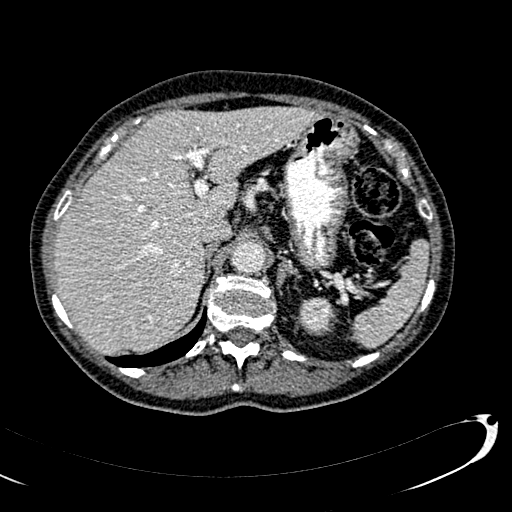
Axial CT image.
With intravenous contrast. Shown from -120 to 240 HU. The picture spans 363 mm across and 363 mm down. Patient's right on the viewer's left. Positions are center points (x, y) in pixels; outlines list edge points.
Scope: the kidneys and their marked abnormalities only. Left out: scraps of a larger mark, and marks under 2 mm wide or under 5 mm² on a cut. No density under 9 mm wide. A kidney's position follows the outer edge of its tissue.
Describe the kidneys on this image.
No right kidney on this image. Left kidney tissue: outline (309, 298) (324, 298) (333, 305) (333, 310) (331, 311) (332, 327) (330, 331) (326, 334) (313, 334) (308, 332) (305, 328) (303, 320) (299, 319) (300, 303) (302, 302) (303, 299), cut through its upper third.
No focal lesion is recorded in the left kidney on this cut.